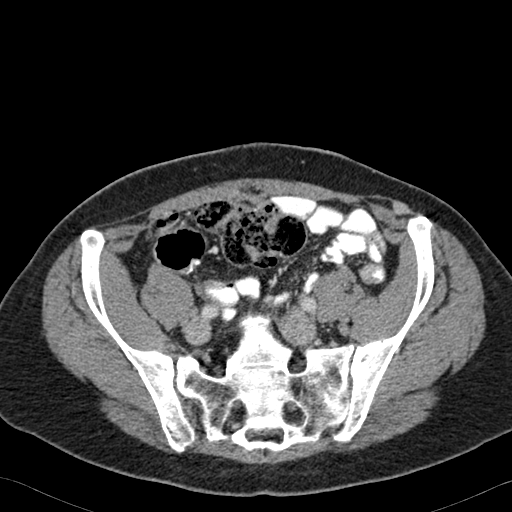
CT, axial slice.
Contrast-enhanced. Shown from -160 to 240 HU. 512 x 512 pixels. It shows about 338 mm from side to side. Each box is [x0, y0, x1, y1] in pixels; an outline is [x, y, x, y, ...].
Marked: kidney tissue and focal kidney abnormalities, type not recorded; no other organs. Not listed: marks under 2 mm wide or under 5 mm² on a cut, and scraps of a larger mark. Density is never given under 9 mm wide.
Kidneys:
The slice lies below the level of the kidneys, by roughly 7 cm; no kidney tissue is cut.